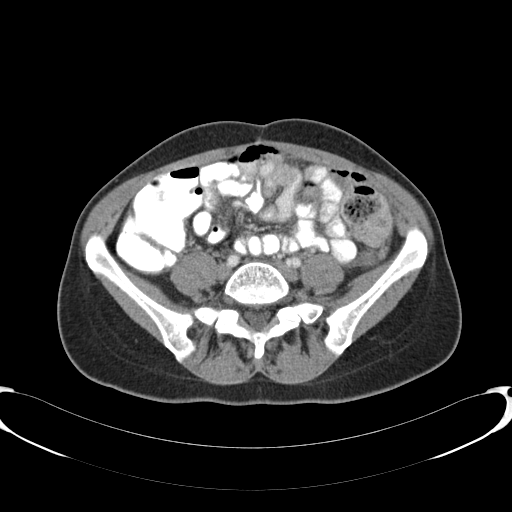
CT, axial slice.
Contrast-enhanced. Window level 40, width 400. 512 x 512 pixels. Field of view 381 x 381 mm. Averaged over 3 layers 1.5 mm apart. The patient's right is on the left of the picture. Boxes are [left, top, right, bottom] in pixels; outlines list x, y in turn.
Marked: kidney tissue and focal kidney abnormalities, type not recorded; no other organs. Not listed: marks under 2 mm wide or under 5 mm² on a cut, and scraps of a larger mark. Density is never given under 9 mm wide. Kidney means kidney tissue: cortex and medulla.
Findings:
No kidney is on this slice, which lies roughly 4 cm below the level of the kidneys.